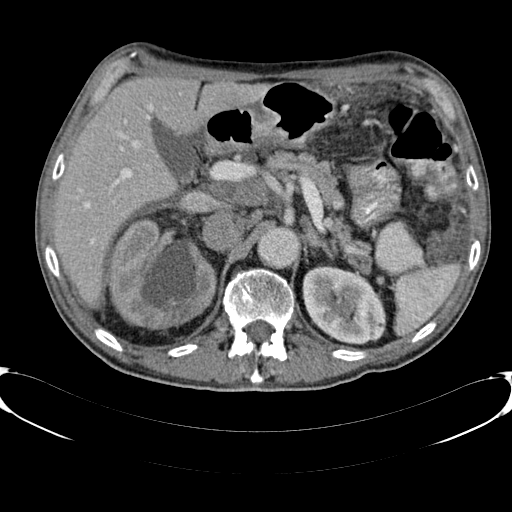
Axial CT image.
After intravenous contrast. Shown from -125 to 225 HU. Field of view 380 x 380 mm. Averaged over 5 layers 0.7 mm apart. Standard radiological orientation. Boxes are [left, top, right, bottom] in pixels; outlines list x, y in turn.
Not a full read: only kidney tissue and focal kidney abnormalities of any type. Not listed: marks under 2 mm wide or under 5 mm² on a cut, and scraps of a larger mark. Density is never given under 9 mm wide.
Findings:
The right renal parenchyma is at [105, 218, 220, 332]. Left kidney tissue: [302, 264, 386, 345]; the slice crosses its upper pole.
Abnormality of the left kidney, at [369, 331, 376, 337]; seen only at its margin on this cut. Left renal abnormality, at [378, 322, 384, 328]; under 5 mm on this cut.